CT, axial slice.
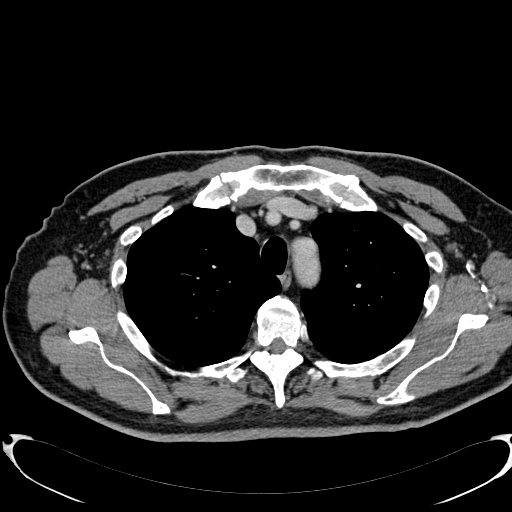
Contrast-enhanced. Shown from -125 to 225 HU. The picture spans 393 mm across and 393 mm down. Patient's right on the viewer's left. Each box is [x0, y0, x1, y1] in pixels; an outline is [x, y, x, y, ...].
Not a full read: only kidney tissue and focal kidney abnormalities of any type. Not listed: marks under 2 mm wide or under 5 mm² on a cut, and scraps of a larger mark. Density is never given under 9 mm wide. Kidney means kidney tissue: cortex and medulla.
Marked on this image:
No kidney is on this slice, which lies roughly 24 cm above the level of the kidneys.